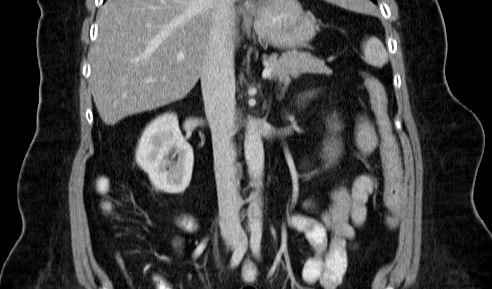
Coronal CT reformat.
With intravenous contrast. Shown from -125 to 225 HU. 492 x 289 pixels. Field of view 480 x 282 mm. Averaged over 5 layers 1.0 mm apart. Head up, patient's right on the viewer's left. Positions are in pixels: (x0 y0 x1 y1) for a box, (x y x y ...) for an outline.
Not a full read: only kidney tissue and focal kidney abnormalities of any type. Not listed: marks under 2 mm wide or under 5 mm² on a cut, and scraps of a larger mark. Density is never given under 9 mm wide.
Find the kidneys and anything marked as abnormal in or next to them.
The right renal parenchyma is at (135 112 196 195). Left kidney tissue: (328 145 339 157).
No focal lesion is recorded in either kidney on this cut.